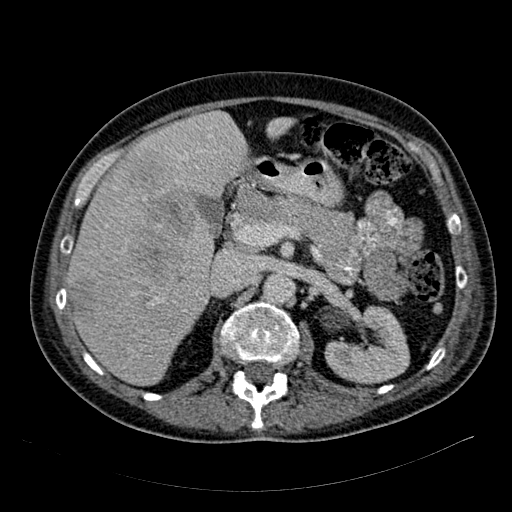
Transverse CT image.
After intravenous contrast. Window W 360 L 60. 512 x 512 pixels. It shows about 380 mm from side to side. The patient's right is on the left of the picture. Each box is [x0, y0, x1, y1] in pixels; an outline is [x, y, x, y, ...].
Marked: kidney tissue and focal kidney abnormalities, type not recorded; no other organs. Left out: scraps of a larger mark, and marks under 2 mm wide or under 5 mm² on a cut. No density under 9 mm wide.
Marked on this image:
The right kidney is not seen on this cut. Left kidney tissue: [323, 304, 412, 384], at the level of its mid portion.
The left kidney shows no marked focal lesion here.